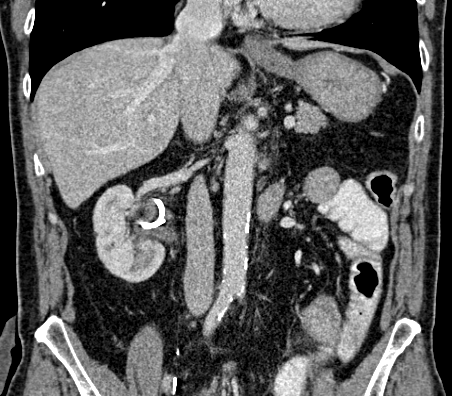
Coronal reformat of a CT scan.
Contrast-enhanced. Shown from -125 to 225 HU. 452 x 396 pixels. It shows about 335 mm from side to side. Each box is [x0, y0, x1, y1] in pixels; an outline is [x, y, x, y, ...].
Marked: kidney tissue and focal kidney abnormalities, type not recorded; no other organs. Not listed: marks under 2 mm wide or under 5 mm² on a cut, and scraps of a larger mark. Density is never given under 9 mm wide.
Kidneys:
Right kidney tissue: outline [118, 184, 125, 184, 133, 192, 133, 202, 130, 204, 125, 213, 125, 225, 128, 233, 131, 236, 133, 236, 133, 238, 136, 241, 156, 242, 162, 245, 165, 250, 163, 262, 156, 273, 148, 280, 141, 283, 129, 283, 122, 278, 112, 274, 103, 264, 98, 255, 98, 235, 94, 230, 94, 209, 98, 199, 101, 197, 103, 193, 111, 187, 116, 186]. The left kidney is absent.
[{"finding": "lesion", "kidney": "right", "notes": "under 5 mm on this cut", "location": "[92, 231, 99, 239]"}]